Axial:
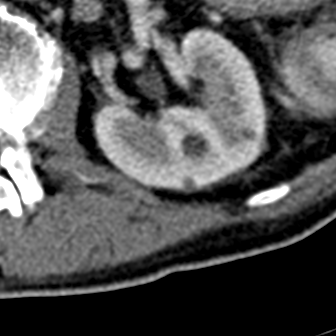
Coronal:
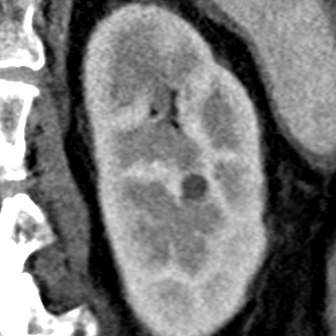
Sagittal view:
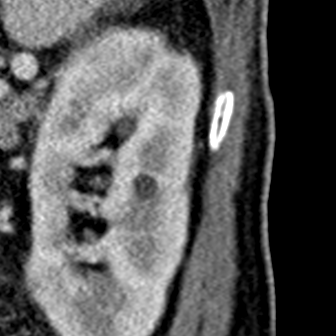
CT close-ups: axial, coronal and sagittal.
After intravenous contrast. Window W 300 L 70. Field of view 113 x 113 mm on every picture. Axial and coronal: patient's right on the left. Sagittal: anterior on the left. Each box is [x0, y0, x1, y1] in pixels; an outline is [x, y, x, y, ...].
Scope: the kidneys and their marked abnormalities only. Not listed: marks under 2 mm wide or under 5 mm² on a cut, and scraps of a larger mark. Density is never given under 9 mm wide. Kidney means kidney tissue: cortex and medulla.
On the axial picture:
Left kidney tissue: [90, 27, 268, 195], cut through its interpolar region.
| Finding | Site and notes | Size | Density | Location |
|---|---|---|---|---|
| abnormality, left kidney | - | 9 by 8 mm | - | [179, 132, 210, 157] |
| abnormality, left kidney | posterior part | 5 by 4 mm | - | [181, 176, 198, 195] |
| abnormality, left kidney | smaller than 5 mm in this plane | - | - | [242, 128, 255, 139] |
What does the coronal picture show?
Left kidney [78, 0, 271, 335].
| Finding | Site and notes | Size | Density | Location |
|---|---|---|---|---|
| abnormality, left kidney | interpolar region | - | - | [179, 184, 211, 201] |
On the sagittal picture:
The left renal parenchyma is at [23, 21, 203, 335].
| Finding | Site and notes | Size | Density | Location |
|---|---|---|---|---|
| abnormality, left kidney | seen only at its margin on this cut | - | - | [78, 43, 100, 55] |
| abnormality, left kidney | posterior interpolar region | - | - | [130, 184, 158, 201] |
Axial [179, 132, 210, 157], coronal [179, 184, 211, 201] and sagittal [130, 184, 158, 201] show the same abnormality: left kidney, interpolar region, axial size 9 by 8 mm.